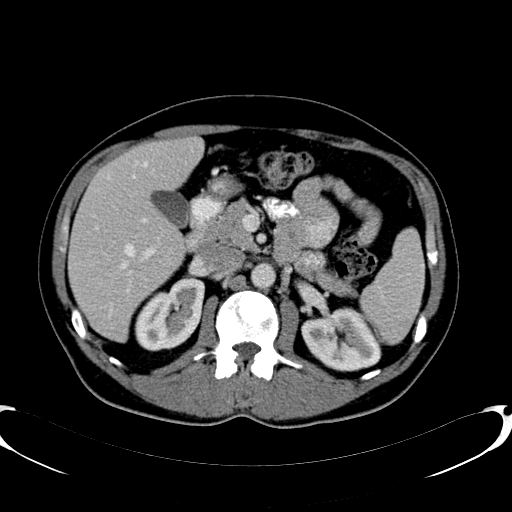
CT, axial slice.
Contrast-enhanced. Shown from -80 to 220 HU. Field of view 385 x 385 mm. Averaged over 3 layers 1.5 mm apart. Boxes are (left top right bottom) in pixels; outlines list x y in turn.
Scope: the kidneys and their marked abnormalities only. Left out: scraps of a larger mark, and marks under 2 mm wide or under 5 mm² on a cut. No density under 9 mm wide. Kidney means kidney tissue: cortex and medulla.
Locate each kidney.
Right kidney tissue: (134 277 207 353); the slice crosses its upper third. The left renal parenchyma is at (300 307 382 373).
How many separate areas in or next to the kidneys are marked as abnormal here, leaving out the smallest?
None.
No focal abnormality is recorded in either kidney on this cut.